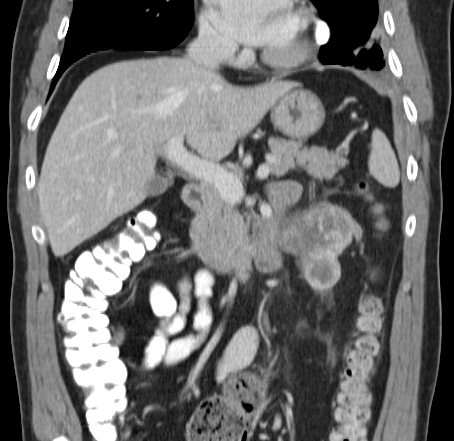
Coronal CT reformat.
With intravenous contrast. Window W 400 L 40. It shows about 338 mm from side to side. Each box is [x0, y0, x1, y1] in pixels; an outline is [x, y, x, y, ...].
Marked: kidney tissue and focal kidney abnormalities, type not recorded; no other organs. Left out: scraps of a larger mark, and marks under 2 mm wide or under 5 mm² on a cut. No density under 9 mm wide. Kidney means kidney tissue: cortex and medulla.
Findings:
The right kidney is not seen on this cut. No left kidney tissue is outlined on this cut, only the focal abnormality.
Focal abnormality of the left kidney, 71 x 63 mm, outline [315, 202, 330, 202, 343, 208, 349, 213, 351, 218, 359, 226, 361, 226, 363, 230, 362, 236, 360, 238, 354, 237, 353, 241, 340, 254, 338, 258, 337, 261, 341, 267, 341, 275, 339, 281, 332, 288, 333, 295, 331, 297, 318, 296, 312, 291, 301, 274, 302, 266, 298, 261, 297, 256, 293, 253, 284, 252, 280, 247, 280, 243, 278, 239, 281, 237, 281, 234, 279, 232, 280, 227, 288, 221, 287, 218, 299, 210, 308, 208]; about 70 HU inside.